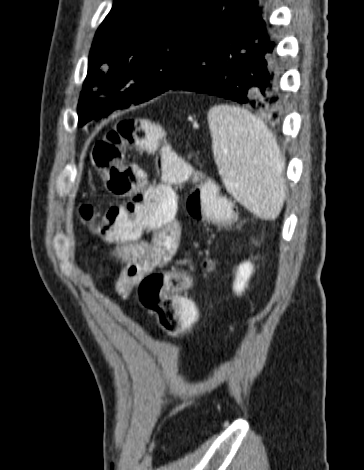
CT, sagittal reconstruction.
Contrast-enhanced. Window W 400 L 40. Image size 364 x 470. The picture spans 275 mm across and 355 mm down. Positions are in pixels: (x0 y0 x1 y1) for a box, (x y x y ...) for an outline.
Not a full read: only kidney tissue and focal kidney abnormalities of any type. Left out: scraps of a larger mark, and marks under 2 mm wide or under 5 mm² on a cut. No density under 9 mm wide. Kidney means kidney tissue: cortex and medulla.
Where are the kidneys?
Left kidney (231 260 256 297).
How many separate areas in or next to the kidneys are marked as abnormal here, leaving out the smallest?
None to list on this cut.